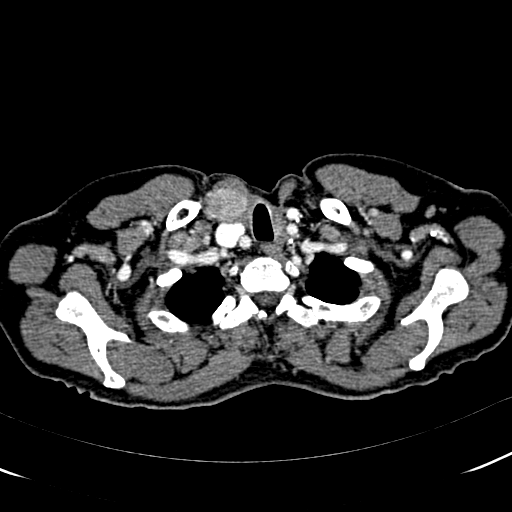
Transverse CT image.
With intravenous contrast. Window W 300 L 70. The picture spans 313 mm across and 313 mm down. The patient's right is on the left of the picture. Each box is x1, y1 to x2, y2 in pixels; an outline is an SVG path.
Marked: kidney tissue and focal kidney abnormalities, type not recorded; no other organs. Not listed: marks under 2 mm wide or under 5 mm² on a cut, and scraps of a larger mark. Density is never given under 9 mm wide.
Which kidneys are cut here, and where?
The slice lies above the level of the kidneys, by roughly 22 cm; no kidney tissue is cut.
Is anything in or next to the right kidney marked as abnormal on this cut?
No.
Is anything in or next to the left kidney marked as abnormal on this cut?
No.